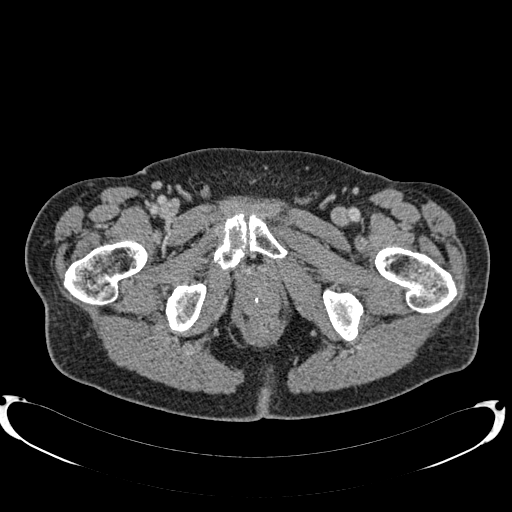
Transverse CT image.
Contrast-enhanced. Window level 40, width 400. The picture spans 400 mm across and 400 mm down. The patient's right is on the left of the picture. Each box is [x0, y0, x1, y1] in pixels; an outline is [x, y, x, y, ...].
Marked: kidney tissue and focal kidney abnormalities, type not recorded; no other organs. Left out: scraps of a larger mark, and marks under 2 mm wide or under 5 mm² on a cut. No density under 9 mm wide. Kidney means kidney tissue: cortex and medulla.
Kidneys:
The slice lies below the level of the kidneys, by roughly 20 cm; no kidney tissue is cut.